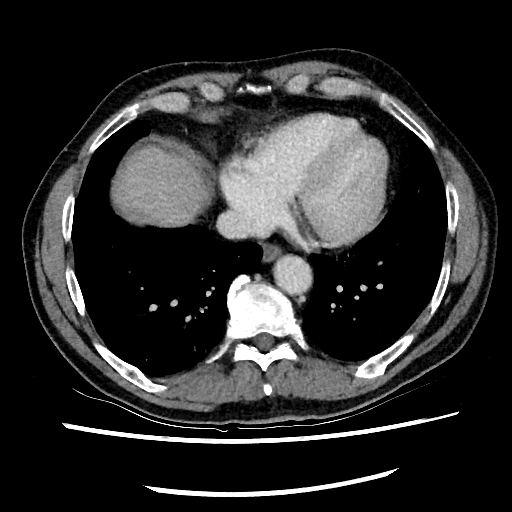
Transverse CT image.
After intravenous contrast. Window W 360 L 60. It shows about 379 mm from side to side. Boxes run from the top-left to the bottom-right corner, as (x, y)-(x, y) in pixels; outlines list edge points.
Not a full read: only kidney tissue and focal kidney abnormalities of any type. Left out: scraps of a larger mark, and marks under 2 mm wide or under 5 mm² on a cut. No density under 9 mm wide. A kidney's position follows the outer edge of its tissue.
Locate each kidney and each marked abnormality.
No kidney is on this slice, which lies about 8 cm above the level of the kidneys.